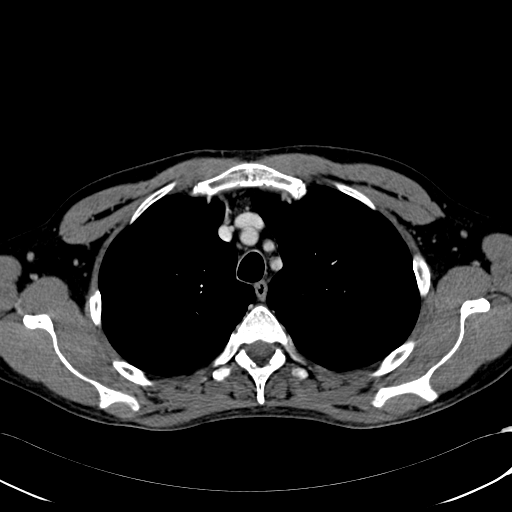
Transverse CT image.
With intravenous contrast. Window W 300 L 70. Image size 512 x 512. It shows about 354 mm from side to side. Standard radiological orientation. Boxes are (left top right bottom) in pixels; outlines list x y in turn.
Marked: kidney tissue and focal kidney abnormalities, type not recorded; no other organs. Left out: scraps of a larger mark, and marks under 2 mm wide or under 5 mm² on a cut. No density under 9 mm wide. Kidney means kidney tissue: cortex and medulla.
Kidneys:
This slice is about 24 cm above the level of the kidneys and shows no kidney.